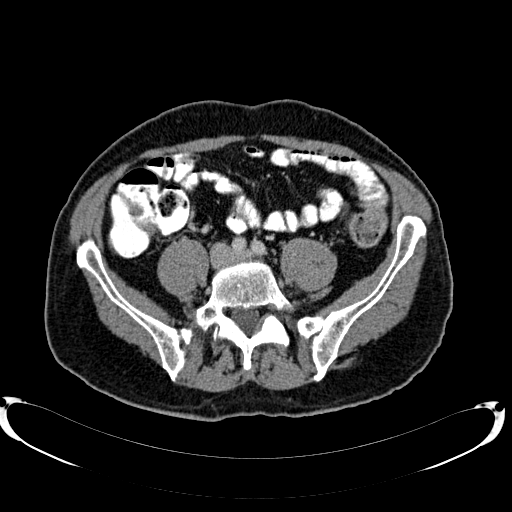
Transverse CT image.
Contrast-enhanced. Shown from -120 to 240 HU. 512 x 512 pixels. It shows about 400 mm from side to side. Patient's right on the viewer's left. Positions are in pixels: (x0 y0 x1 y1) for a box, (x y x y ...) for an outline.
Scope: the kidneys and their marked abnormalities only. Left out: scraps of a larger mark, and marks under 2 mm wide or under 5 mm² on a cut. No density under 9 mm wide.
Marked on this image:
This slice is roughly 5 cm below the level of the kidneys and shows no kidney.